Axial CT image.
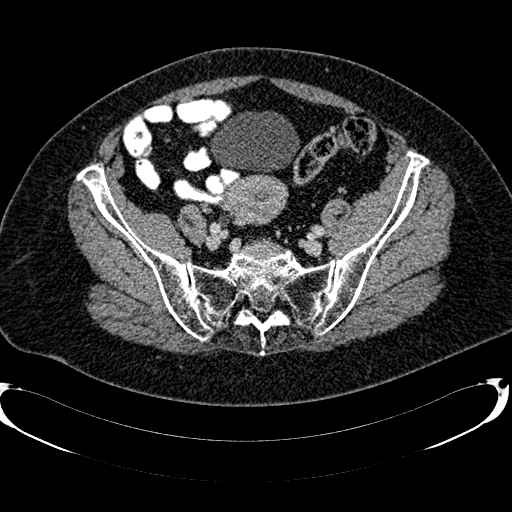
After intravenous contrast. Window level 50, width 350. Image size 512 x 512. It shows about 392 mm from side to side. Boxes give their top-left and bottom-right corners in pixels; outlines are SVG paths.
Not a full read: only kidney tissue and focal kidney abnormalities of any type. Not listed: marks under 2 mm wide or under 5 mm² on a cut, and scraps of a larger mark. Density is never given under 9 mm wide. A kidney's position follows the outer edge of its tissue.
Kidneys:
This slice is roughly 8 cm below the level of the kidneys and shows no kidney.